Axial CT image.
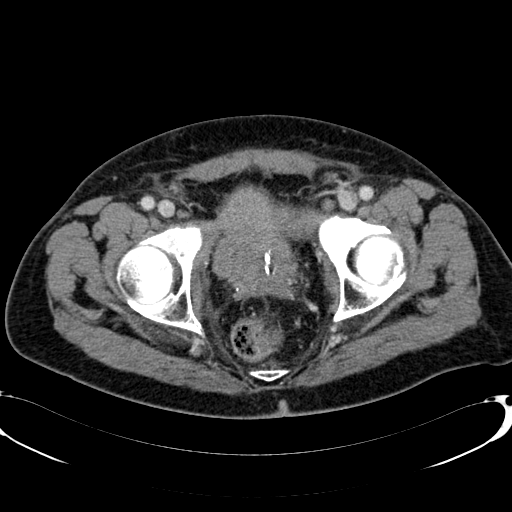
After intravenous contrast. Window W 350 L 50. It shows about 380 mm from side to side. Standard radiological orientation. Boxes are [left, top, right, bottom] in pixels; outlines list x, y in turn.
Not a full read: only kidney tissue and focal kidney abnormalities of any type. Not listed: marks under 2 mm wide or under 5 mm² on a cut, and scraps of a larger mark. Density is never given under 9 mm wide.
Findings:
The slice lies below the level of the kidneys, by about 16 cm; no kidney tissue is cut.